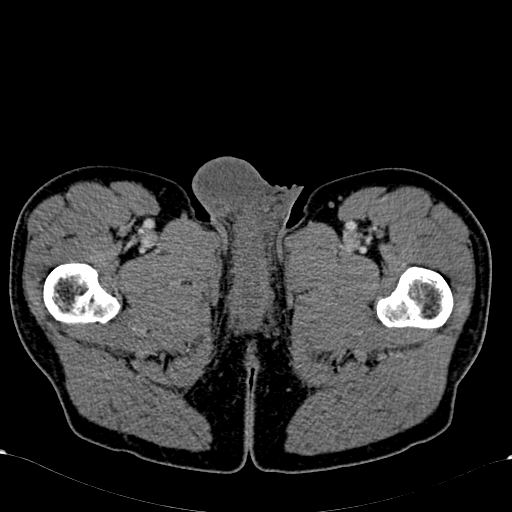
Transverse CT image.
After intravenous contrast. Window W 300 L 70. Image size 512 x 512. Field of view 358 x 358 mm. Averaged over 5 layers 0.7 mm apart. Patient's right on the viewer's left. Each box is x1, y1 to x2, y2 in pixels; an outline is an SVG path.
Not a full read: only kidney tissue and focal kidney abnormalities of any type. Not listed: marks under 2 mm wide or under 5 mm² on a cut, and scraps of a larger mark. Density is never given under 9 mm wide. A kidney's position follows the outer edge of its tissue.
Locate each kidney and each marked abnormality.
This slice is about 24 cm below the level of the kidney and shows no kidney.